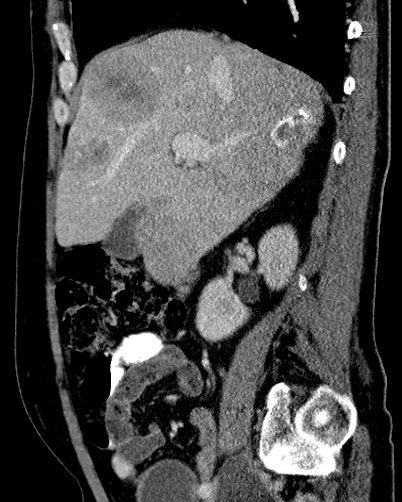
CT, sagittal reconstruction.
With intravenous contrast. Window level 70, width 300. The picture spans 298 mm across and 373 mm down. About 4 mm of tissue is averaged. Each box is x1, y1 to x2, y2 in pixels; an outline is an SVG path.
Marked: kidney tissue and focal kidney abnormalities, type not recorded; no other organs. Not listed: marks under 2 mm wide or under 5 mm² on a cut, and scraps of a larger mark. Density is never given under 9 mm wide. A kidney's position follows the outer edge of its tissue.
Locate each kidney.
Right kidney tissue: in two parts, outline M218 278H224L230 284L240 300L251 312L243 323L237 326L224 338L219 340H208L202 337L198 328V307L202 293L206 287Z and outline M279 226H290L296 233L300 241V246L298 249L295 266L288 283L283 289L274 290L265 280L262 262L258 253V248L264 237L274 228Z.
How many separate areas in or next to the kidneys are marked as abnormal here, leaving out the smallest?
None to list on this cut.